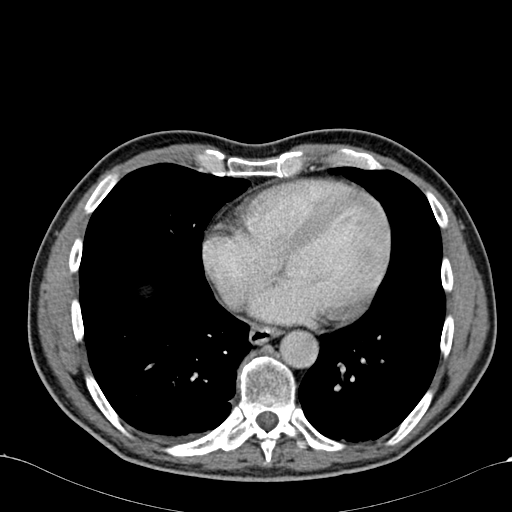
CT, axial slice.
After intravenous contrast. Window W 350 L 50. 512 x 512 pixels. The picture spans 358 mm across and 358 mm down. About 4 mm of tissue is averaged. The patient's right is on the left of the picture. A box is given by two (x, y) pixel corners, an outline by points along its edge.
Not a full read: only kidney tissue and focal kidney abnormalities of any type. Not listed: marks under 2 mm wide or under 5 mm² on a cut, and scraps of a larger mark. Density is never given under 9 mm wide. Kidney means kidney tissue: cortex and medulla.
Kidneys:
The slice lies above the level of the kidney, by about 9 cm; no kidney tissue is cut.